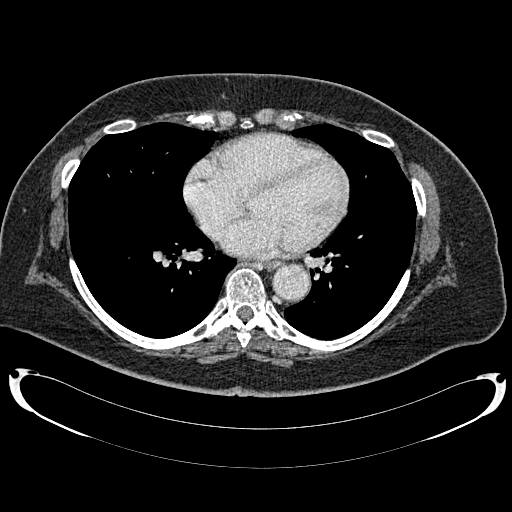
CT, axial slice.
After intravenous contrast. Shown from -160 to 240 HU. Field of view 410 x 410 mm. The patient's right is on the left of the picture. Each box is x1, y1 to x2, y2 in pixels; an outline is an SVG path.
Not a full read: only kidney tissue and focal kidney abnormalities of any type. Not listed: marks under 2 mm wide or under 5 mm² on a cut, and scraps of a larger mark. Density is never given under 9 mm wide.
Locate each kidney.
This slice is about 15 cm above the level of the kidney and shows no kidney.
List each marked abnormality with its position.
None.